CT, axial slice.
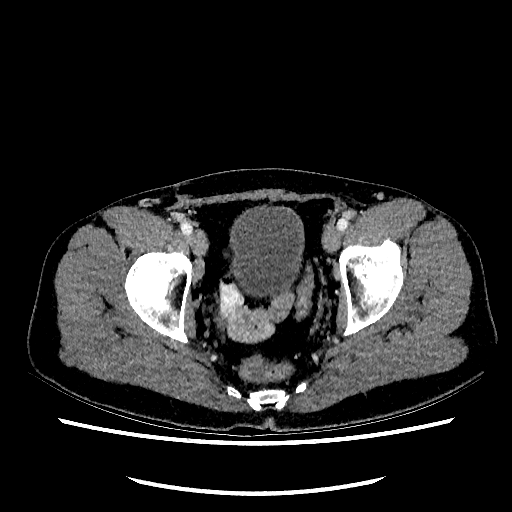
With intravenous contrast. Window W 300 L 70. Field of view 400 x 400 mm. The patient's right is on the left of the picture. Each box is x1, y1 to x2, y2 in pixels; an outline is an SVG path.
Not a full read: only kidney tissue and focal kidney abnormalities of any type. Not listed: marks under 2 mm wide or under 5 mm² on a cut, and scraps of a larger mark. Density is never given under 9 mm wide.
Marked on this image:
The slice lies below the level of the kidneys, by roughly 16 cm; no kidney tissue is cut.